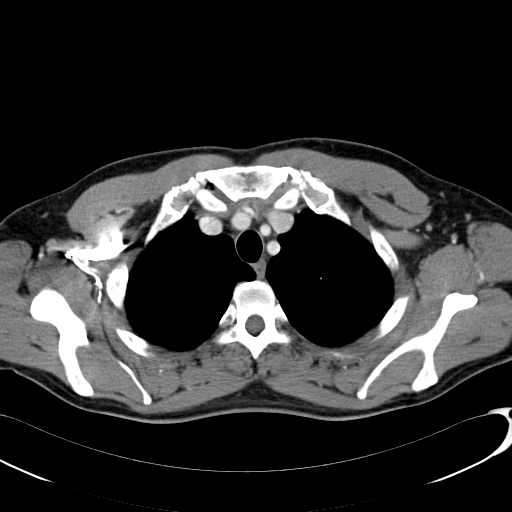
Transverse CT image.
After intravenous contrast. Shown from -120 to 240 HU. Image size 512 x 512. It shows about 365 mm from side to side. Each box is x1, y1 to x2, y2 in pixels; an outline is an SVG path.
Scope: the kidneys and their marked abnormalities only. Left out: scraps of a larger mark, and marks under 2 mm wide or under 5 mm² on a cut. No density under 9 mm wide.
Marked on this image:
This slice is about 24 cm above the level of the kidneys and shows no kidney.